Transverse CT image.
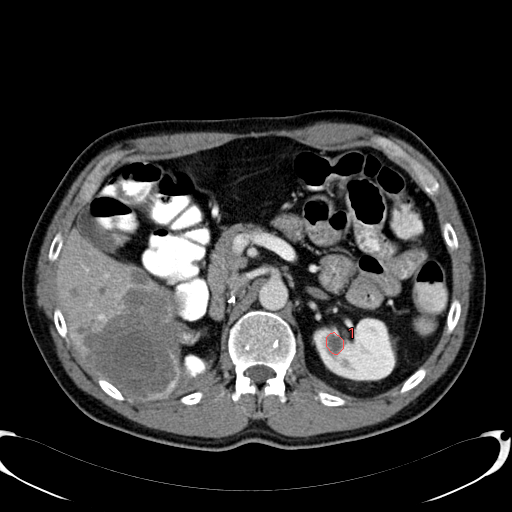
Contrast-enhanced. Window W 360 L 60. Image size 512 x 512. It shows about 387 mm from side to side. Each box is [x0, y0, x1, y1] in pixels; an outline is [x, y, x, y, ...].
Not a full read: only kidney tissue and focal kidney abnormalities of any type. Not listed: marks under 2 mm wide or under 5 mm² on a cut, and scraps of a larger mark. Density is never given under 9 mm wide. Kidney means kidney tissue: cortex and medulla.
The right kidney is absent. Left kidney tissue: outline [363, 319, 377, 319, 385, 324, 386, 328, 388, 329, 390, 343, 392, 344, 394, 355, 396, 356, 396, 365, 394, 366, 393, 372, 388, 377, 382, 378, 381, 380, 377, 381, 351, 380, 350, 378, 339, 376, 338, 374, 333, 373, 325, 366, 323, 361, 321, 360, 314, 340, 316, 331, 318, 331, 321, 328, 331, 328, 334, 333, 337, 332, 339, 333, 339, 336, 334, 334, 331, 335, 328, 338, 328, 346, 333, 352, 337, 353, 342, 348, 343, 345, 350, 344, 355, 340, 357, 324], at the level of its mid portion.
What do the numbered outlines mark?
1. The left kidney has a focal abnormality of 14 by 11 mm, medial part, mean about 25 HU, darker than the nearby kidney tissue (about 155 HU).